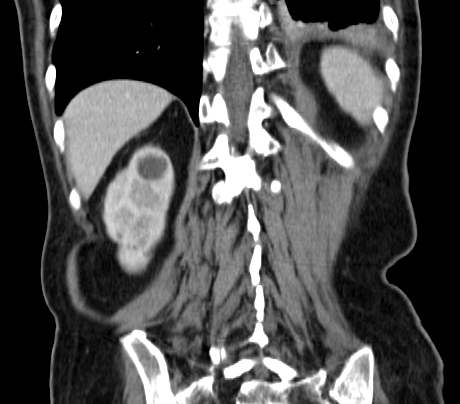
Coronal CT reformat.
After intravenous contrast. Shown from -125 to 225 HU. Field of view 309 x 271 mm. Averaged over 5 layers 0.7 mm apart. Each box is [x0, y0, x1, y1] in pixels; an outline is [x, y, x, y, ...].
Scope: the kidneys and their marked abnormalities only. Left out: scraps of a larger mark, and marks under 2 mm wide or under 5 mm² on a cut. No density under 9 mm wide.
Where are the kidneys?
The right renal parenchyma is at [102, 143, 176, 275]. The left kidney is not seen on this cut.
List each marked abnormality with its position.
The right kidney has an abnormality of 20 x 16 mm, upper pole, at [137, 155, 167, 181]; about 10 HU inside, near water density.